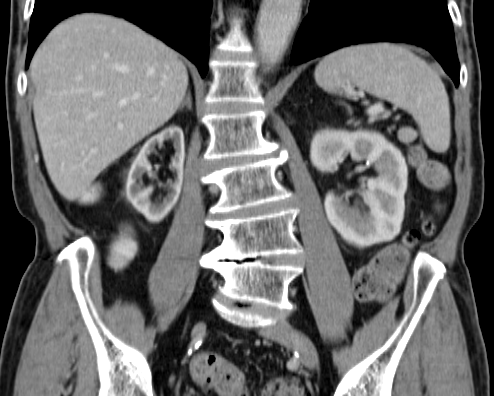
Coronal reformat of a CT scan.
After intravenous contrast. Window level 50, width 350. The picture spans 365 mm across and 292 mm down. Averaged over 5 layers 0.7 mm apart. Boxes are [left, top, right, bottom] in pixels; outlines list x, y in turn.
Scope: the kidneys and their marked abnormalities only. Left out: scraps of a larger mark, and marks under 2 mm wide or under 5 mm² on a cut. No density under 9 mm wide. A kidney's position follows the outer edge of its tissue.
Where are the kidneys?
Right kidney tissue: outline [172, 125, 179, 126, 184, 134, 185, 160, 181, 193, 173, 209, 167, 216, 161, 221, 152, 223, 133, 207, 126, 194, 126, 184, 130, 167, 138, 156, 138, 153, 144, 144, 155, 134, 157, 134, 166, 127]. Left kidney tissue: outline [326, 128, 342, 129, 348, 131, 365, 130, 378, 132, 391, 142, 403, 155, 408, 169, 408, 183, 406, 193, 404, 196, 405, 209, 401, 229, 399, 234, 393, 240, 383, 244, 374, 244, 367, 248, 359, 248, 347, 242, 338, 234, 330, 223, 326, 215, 325, 209, 326, 195, 330, 192, 338, 195, 347, 195, 348, 203, 352, 207, 365, 209, 366, 204, 364, 201, 364, 193, 368, 184, 368, 180, 376, 175, 376, 172, 375, 168, 372, 165, 369, 165, 364, 160, 354, 160, 352, 156, 349, 154, 346, 156, 343, 162, 340, 163, 334, 171, 330, 173, 323, 173, 319, 171, 311, 162, 311, 142, 314, 135, 319, 130].
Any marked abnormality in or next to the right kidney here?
None to list on this cut.
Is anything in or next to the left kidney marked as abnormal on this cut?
No. No focal lesion is recorded in the left kidney on this cut.